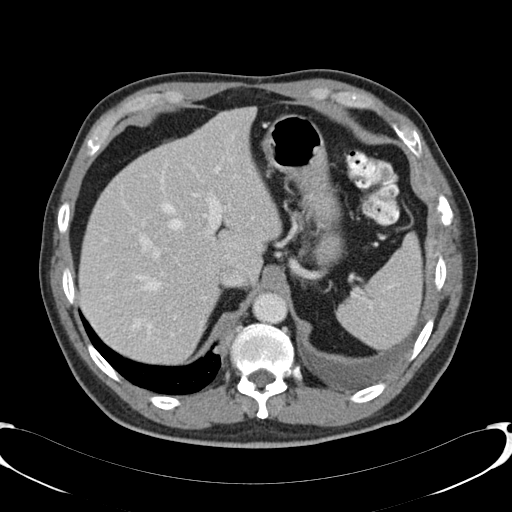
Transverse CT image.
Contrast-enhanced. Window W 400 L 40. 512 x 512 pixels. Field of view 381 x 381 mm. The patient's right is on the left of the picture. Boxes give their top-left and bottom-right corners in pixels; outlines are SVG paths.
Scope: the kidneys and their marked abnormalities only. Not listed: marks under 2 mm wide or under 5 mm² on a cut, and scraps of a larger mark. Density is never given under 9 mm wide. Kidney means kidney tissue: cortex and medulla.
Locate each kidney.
No kidney is on this slice, which lies roughly 3 cm above the level of the kidneys.
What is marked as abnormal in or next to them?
None.